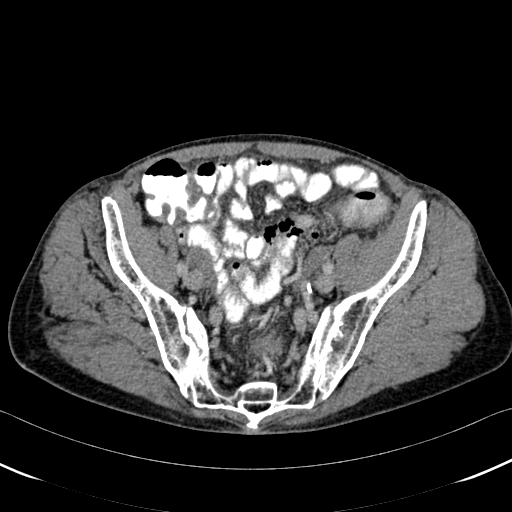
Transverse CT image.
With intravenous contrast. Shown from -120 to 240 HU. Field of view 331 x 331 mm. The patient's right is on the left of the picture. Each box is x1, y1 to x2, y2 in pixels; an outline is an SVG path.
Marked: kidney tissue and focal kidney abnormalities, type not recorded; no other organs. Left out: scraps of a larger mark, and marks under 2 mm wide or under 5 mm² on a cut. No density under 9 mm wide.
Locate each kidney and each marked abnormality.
This slice is about 4 cm below the level of the kidneys and shows no kidney.